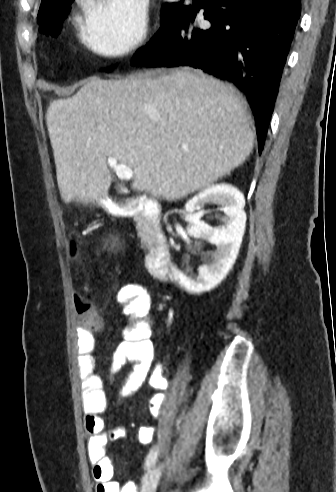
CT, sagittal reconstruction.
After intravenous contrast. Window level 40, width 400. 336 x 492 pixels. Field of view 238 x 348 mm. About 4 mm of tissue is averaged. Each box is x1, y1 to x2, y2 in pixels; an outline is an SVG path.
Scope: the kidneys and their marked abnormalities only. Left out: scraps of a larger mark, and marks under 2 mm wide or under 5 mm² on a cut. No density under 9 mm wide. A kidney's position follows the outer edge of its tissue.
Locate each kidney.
The right renal parenchyma is at x1=172 y1=182 x2=249 y2=295.
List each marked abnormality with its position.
No abnormality is recorded in the right kidney on this cut.